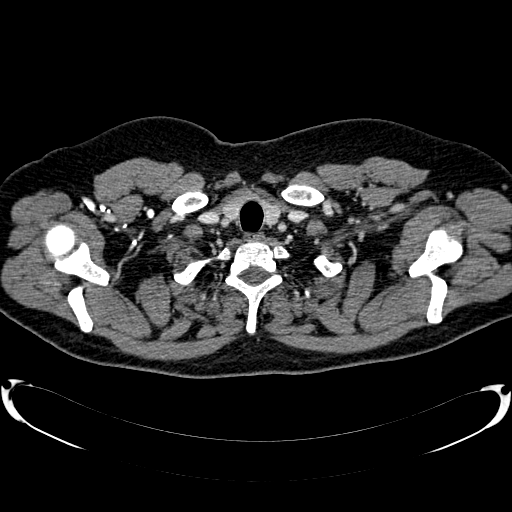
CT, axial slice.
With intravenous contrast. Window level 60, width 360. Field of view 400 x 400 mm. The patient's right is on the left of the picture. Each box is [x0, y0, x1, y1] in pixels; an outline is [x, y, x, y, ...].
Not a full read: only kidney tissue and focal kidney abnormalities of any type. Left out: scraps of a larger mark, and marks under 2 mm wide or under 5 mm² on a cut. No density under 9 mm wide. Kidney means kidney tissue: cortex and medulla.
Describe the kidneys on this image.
The slice lies above the level of the kidneys, by about 28 cm; no kidney tissue is cut.